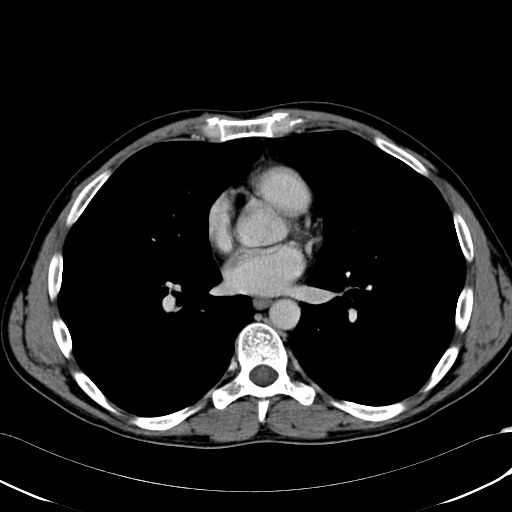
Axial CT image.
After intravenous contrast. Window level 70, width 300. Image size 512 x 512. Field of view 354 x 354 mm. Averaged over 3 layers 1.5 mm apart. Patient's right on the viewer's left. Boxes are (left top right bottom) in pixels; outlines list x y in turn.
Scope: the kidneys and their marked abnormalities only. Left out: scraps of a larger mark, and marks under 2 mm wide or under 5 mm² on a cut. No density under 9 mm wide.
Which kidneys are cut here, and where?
This slice is roughly 13 cm above the level of the kidneys and shows no kidney.
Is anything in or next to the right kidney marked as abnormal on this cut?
No.
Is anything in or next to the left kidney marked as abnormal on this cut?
No.